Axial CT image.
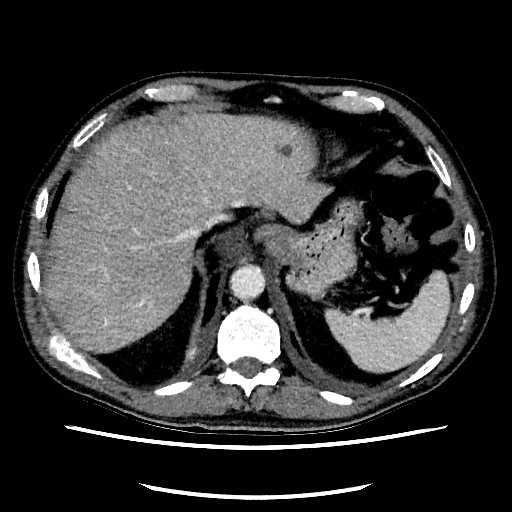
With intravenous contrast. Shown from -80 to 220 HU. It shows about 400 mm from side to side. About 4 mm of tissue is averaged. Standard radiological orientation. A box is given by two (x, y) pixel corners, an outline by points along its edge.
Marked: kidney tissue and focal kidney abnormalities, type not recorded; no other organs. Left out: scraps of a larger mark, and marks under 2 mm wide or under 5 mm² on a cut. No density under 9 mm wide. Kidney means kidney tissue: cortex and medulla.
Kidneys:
No kidney is on this slice, which lies less than 3 cm above the level of the kidneys.